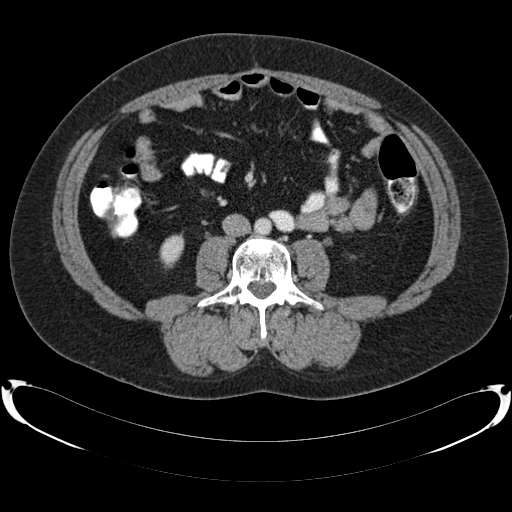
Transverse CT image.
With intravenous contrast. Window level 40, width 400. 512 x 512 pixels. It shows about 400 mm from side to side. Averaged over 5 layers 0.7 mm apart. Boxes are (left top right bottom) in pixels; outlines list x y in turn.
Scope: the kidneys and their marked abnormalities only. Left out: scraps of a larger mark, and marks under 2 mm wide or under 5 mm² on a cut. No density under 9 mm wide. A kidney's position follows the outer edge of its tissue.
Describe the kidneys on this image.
Right kidney tissue: outline (174 234 182 234 184 239 183 252 179 259 175 261 174 264 164 265 164 263 161 261 160 257 161 246 163 245 163 243 166 239 173 236), at the level of its lower pole. No left kidney on this image.
No focal abnormality is marked in the right kidney on this image.